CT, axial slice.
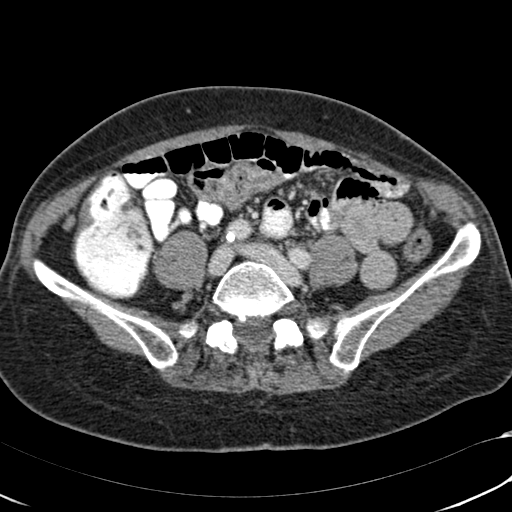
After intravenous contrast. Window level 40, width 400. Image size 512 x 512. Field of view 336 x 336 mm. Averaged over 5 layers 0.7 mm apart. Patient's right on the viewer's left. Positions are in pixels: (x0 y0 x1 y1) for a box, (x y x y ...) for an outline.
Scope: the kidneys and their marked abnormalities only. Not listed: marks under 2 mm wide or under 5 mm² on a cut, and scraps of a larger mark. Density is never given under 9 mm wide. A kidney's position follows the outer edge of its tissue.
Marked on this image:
The slice lies below the level of the kidneys, by roughly 4 cm; no kidney tissue is cut.